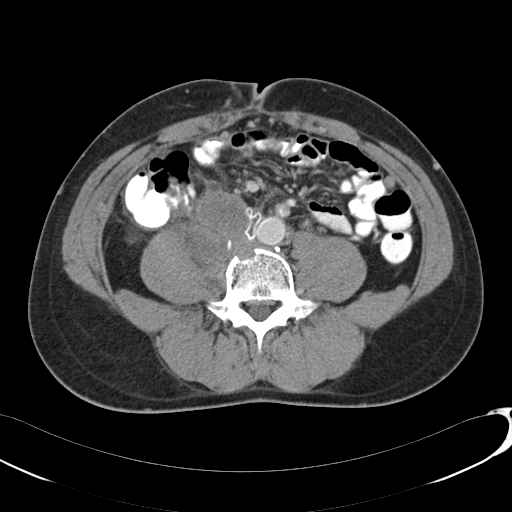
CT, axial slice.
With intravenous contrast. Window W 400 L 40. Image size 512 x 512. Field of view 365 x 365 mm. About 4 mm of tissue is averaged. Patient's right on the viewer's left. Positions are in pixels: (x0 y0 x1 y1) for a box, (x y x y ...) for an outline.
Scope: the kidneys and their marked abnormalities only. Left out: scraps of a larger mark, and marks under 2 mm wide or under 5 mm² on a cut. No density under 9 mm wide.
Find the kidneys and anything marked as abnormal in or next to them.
The slice lies below the level of the kidneys, by about 3 cm; no kidney tissue is cut.